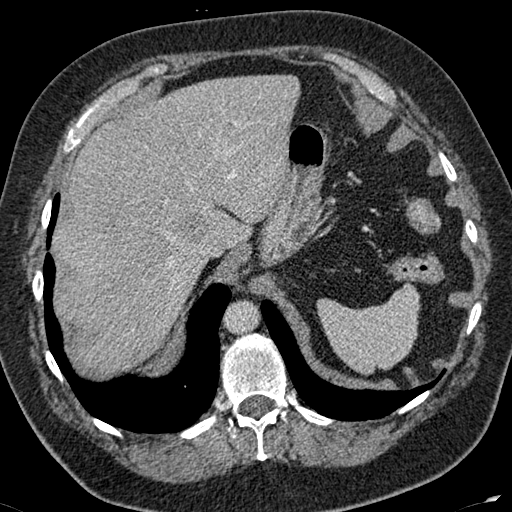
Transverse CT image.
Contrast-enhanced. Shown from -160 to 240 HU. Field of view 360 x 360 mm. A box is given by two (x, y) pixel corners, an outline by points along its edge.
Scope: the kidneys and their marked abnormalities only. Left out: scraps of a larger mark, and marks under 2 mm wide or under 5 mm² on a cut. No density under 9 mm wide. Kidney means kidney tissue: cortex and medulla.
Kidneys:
No kidney is on this slice, which lies about 3 cm above the level of the kidneys.